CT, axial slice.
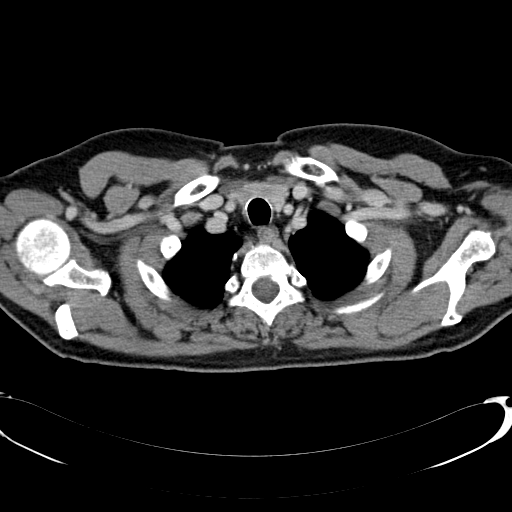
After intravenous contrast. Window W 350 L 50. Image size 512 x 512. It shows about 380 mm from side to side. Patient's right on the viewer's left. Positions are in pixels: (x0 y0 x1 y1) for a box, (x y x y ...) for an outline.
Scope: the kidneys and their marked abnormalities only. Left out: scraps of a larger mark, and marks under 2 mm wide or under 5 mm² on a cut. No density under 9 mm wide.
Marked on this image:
This slice is about 23 cm above the level of the kidneys and shows no kidney.